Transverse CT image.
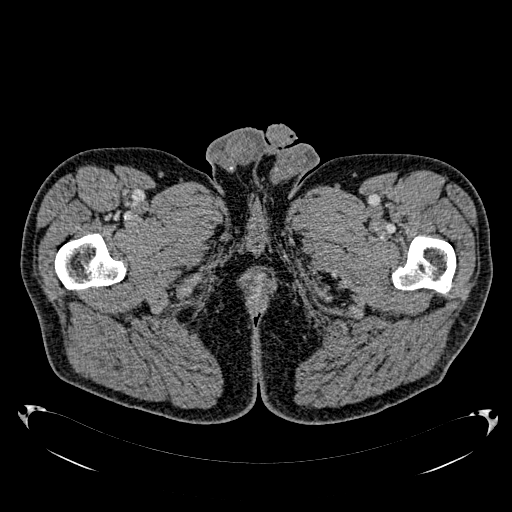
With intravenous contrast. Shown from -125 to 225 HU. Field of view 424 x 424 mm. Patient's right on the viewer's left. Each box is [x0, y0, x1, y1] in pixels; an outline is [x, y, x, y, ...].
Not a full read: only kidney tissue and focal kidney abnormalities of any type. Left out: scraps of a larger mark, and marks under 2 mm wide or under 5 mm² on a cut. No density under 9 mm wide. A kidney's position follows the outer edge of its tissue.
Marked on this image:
The slice lies below the level of the kidney, by roughly 26 cm; no kidney tissue is cut.